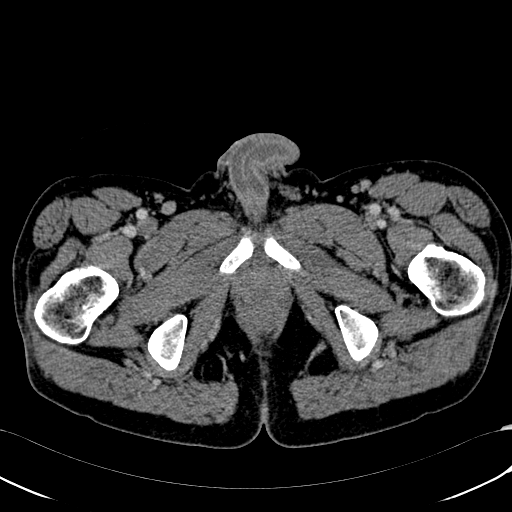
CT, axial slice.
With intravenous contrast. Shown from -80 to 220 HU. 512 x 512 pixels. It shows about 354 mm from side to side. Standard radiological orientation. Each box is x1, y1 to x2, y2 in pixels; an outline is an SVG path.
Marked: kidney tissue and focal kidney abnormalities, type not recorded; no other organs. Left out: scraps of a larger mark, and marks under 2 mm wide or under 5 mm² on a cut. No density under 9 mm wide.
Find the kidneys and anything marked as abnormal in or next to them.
No kidney is on this slice, which lies roughly 21 cm below the level of the kidneys.